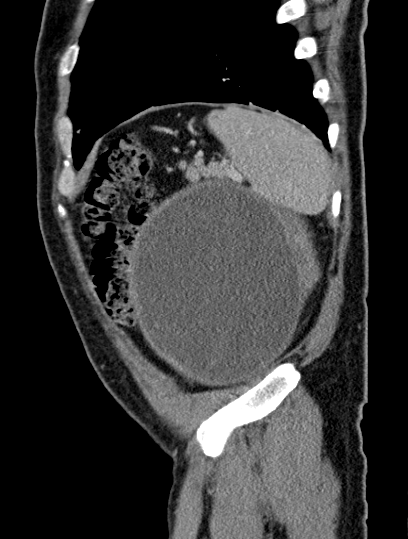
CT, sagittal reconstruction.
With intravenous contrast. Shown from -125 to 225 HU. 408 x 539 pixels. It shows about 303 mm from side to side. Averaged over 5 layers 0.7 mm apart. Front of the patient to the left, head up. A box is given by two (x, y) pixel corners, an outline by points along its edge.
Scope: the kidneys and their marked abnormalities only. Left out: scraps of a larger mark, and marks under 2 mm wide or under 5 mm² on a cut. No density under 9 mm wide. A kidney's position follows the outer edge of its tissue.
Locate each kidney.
Left kidney tissue: outline (272, 207) (299, 220) (304, 230) (312, 241) (315, 255) (315, 276) (314, 283) (304, 300) (300, 290) (300, 281) (295, 270) (294, 255) (292, 249) (281, 223).
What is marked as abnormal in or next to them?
- The left kidney has an abnormality of 15.2 x 13.2 cm, outline (208, 181) (226, 181) (241, 186) (255, 193) (273, 209) (282, 224) (292, 248) (294, 254) (295, 269) (300, 279) (300, 288) (304, 299) (302, 316) (296, 333) (289, 346) (280, 358) (273, 365) (270, 365) (263, 373) (256, 377) (246, 381) (224, 385) (202, 384) (190, 376) (182, 374) (163, 359) (147, 341) (145, 333) (142, 329) (133, 307) (129, 275) (131, 251) (138, 235) (147, 220) (163, 203) (178, 192) (193, 185); average density 10 HU, close to water in density.